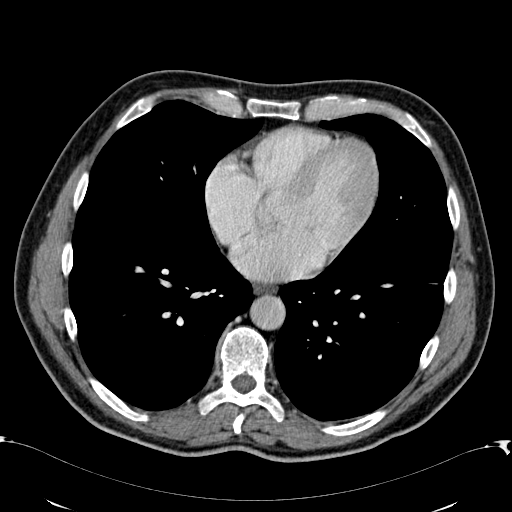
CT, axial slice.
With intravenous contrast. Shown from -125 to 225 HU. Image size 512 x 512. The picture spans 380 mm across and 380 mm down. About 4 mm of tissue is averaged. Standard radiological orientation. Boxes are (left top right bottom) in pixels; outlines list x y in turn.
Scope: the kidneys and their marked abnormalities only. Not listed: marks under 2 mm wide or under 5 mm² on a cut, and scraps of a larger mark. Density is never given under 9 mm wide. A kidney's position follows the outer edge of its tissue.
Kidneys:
No kidney is on this slice, which lies roughly 7 cm above the level of the kidneys.